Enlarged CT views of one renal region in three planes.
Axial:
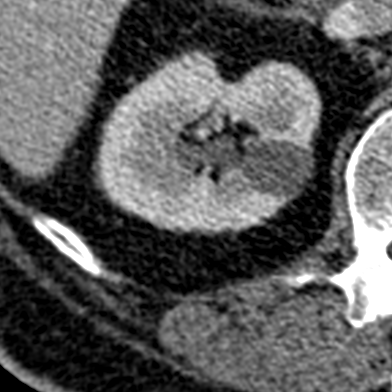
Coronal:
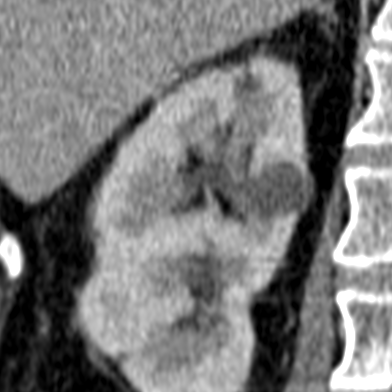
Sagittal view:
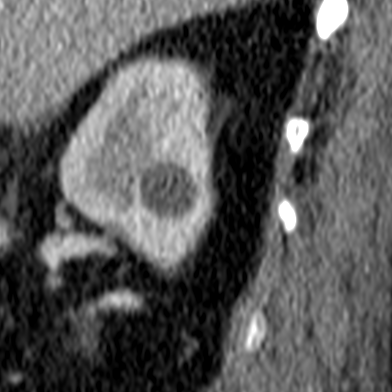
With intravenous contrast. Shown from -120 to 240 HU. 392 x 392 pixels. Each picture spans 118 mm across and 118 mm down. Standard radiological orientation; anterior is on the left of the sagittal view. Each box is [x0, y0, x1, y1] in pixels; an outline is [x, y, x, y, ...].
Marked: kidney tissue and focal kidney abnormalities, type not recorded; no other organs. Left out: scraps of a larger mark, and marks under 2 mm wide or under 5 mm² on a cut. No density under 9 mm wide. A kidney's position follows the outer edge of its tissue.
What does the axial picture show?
Right kidney tissue: outline [184, 55, 206, 55, 207, 59, 212, 61, 215, 67, 215, 75, 225, 82, 236, 82, 246, 72, 257, 66, 267, 63, 286, 63, 299, 69, 303, 76, 316, 86, 319, 96, 319, 123, 309, 146, 300, 145, 293, 140, 259, 139, 259, 134, 251, 126, 250, 119, 233, 112, 224, 112, 217, 115, 212, 123, 199, 123, 193, 126, 183, 133, 177, 144, 177, 157, 185, 167, 193, 170, 198, 175, 209, 175, 214, 183, 219, 183, 224, 175, 239, 170, 245, 181, 263, 194, 286, 198, 283, 207, 274, 216, 251, 227, 244, 227, 239, 232, 197, 232, 192, 229, 161, 229, 161, 226, 156, 221, 145, 216, 135, 216, 129, 213, 126, 208, 115, 202, 114, 196, 104, 188, 104, 182, 101, 177, 101, 149, 104, 144, 104, 132, 109, 116, 117, 111, 120, 102, 126, 99, 139, 83, 146, 82, 151, 77, 156, 77, 163, 67, 176, 63].
- 23 x 20 mm lesion of the right kidney, medial part, at [238, 138, 315, 199]; attenuation near 10 HU, near water density, lower than the kidney tissue beside it (about 95 HU).
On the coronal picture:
Right kidney tissue: outline [265, 49, 279, 54, 281, 61, 296, 70, 299, 76, 304, 117, 304, 158, 310, 167, 310, 172, 303, 172, 294, 163, 265, 163, 261, 167, 254, 168, 252, 161, 241, 145, 233, 138, 227, 138, 217, 144, 208, 155, 190, 159, 184, 166, 181, 176, 185, 193, 191, 200, 190, 205, 192, 207, 212, 207, 226, 222, 235, 221, 244, 207, 249, 207, 252, 210, 252, 215, 264, 223, 271, 222, 276, 218, 286, 217, 292, 213, 299, 214, 294, 226, 293, 235, 286, 245, 280, 266, 274, 272, 264, 291, 252, 300, 247, 310, 247, 314, 253, 328, 253, 359, 249, 374, 244, 380, 240, 391, 137, 391, 118, 361, 113, 357, 107, 357, 94, 344, 79, 316, 79, 299, 94, 269, 94, 258, 98, 250, 98, 245, 93, 233, 93, 214, 101, 194, 104, 179, 117, 161, 122, 146, 129, 142, 134, 134, 144, 126, 160, 103, 200, 74, 208, 73, 221, 64, 243, 63, 252, 54, 259, 53].
Lesion of the right kidney, upper third, 10 x 8 mm, at [233, 68, 263, 104].
22 x 18 mm lesion of the right kidney, medial part, at [238, 161, 315, 225].
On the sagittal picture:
Right kidney [57, 49, 217, 272].
The right kidney has a lesion of 18 x 18 mm, posterior part, at [136, 161, 199, 220].
Axial [238, 138, 315, 199], coronal [238, 161, 315, 225] and sagittal [136, 161, 199, 220] show the same lesion: right kidney, medial part, at the junction of the middle third and upper third, 22 mm wide, 18 mm deep and 18 mm tall on these cuts.